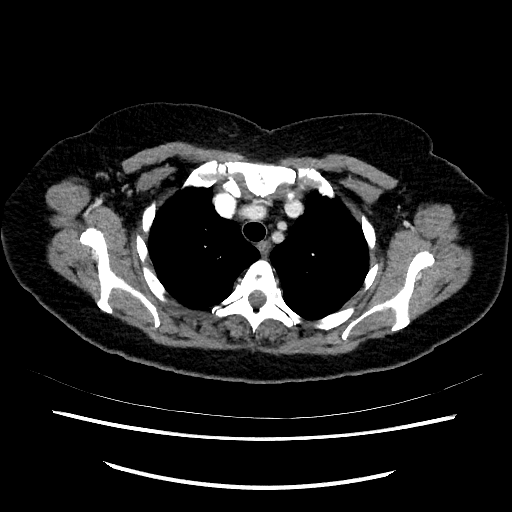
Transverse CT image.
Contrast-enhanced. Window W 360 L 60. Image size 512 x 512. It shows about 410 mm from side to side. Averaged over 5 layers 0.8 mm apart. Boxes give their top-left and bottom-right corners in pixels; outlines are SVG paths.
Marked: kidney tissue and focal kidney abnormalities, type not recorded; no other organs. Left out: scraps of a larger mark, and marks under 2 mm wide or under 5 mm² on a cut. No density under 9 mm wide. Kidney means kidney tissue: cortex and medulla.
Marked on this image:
This slice is roughly 21 cm above the level of the kidneys and shows no kidney.